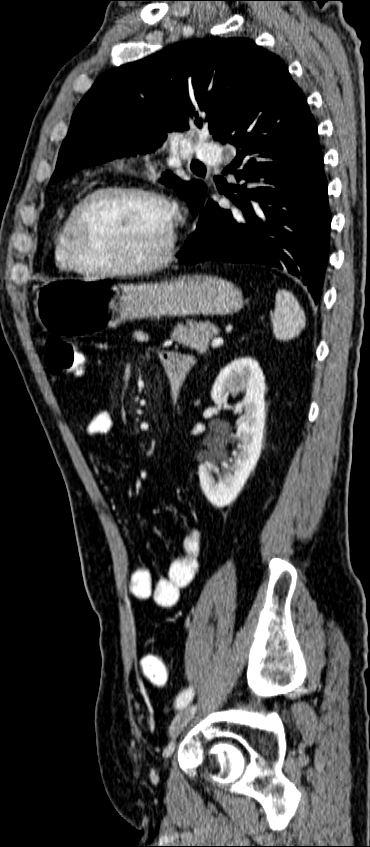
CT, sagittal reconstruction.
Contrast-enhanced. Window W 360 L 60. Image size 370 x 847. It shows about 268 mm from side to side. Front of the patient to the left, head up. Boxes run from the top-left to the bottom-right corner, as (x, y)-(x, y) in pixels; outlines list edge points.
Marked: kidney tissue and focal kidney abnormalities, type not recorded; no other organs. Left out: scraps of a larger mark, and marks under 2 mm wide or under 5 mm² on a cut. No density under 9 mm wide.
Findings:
Left kidney tissue: (196, 356)-(268, 509).
No lesion is recorded in the left kidney on this cut.